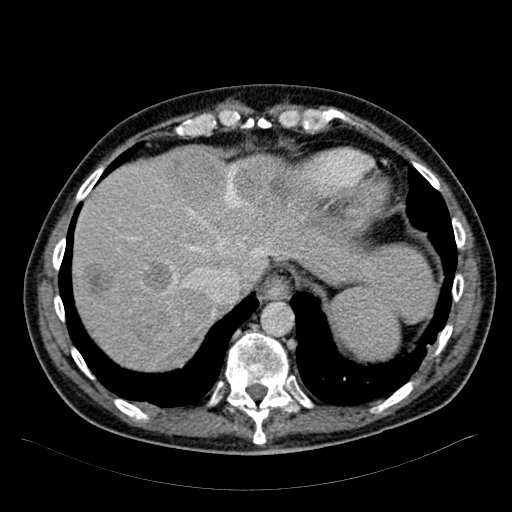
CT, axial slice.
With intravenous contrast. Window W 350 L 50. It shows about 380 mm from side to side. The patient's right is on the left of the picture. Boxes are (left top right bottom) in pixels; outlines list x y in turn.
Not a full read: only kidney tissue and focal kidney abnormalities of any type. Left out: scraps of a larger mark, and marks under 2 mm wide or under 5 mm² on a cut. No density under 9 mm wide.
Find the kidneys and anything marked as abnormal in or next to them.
No kidney is on this slice, which lies roughly 4 cm above the level of the kidneys.